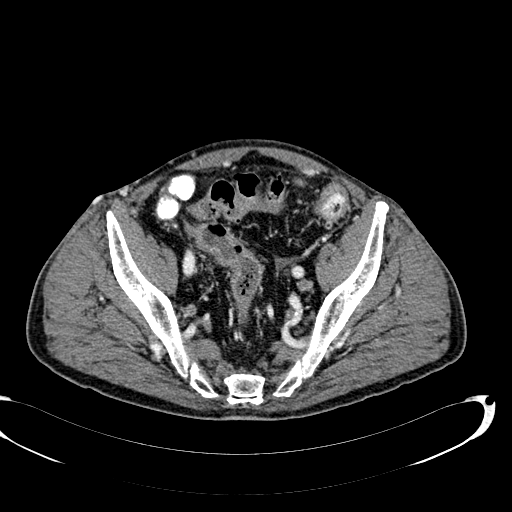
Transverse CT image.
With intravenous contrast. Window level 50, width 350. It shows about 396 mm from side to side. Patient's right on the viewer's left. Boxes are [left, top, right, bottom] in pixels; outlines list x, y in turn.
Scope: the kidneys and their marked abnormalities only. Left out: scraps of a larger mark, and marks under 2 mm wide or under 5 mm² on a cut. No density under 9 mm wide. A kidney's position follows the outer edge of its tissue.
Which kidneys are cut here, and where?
No kidney is on this slice, which lies roughly 10 cm below the level of the kidney.
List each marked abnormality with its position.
None.